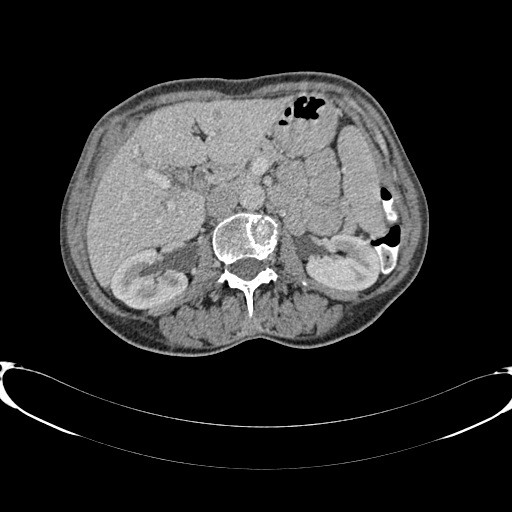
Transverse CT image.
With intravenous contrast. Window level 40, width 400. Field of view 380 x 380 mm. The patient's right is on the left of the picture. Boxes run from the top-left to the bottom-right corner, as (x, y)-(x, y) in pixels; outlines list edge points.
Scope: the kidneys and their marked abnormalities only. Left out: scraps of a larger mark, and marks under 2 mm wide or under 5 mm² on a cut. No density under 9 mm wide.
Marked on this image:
Right kidney (110, 247)-(190, 311), cut through its middle third. Left kidney (305, 232)-(383, 293); the slice crosses its middle third.
No focal abnormality is recorded in either kidney on this cut.